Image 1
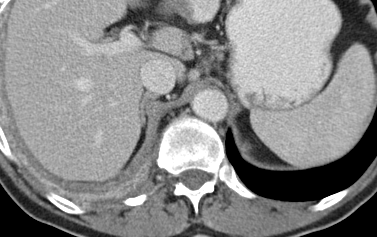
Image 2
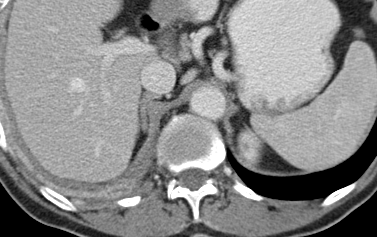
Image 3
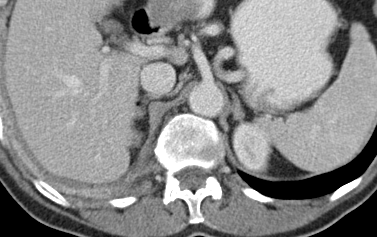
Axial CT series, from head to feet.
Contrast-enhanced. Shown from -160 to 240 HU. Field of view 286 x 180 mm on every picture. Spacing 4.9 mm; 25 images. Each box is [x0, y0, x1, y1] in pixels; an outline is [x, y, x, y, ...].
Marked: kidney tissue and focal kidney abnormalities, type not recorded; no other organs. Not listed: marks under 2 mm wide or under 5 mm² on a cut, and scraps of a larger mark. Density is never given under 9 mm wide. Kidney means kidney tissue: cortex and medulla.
The left kidney comes into view on image 2. Lesion of the left kidney, upper pole, 6 x 5 mm, seen on image 2, [242, 142, 250, 152].
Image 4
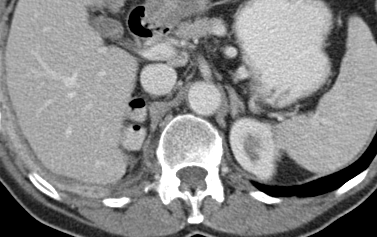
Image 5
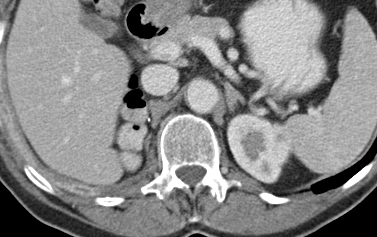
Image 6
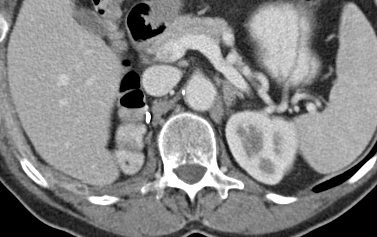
Image 5: left kidney [226, 113, 292, 185]. Lesion of the left kidney, lateral upper pole, 5 x 5 mm, on image 5 at [277, 134, 286, 142].
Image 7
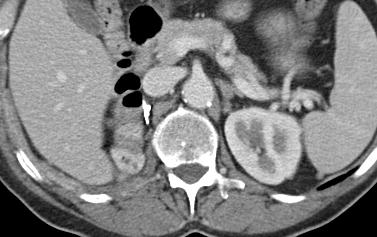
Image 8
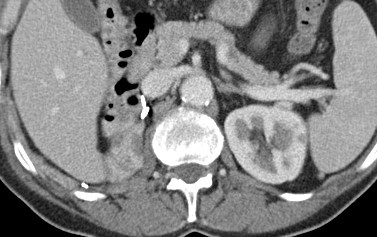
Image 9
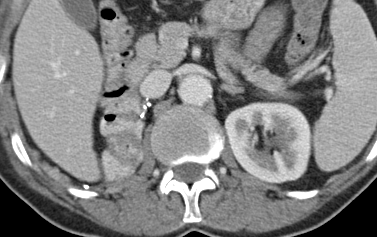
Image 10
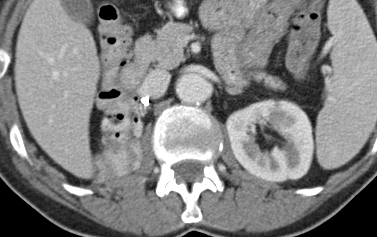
Image 10: left kidney [225, 98, 316, 185]. The left kidney has a lesion of 6 x 6 mm, lateral part, at the junction of the mid portion and upper pole, on image 8 at [297, 133, 306, 143]. Lesion of the left kidney, anterior mid portion, 5 x 4 mm, on image 10 at [274, 101, 280, 108].
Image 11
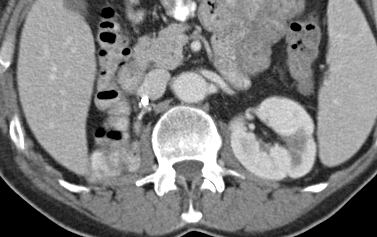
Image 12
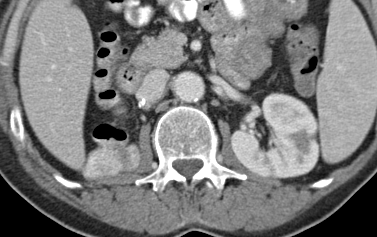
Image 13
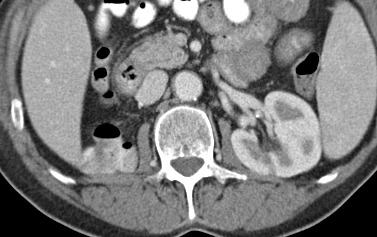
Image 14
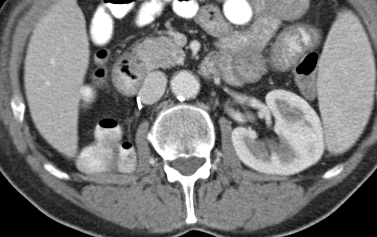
On image 13, left kidney [230, 89, 324, 180].
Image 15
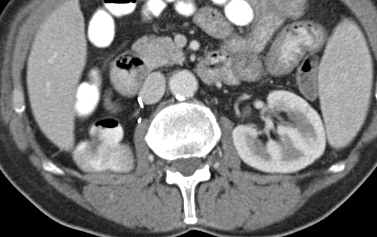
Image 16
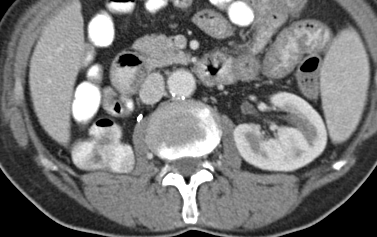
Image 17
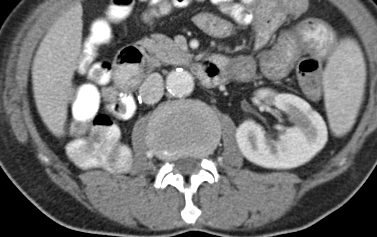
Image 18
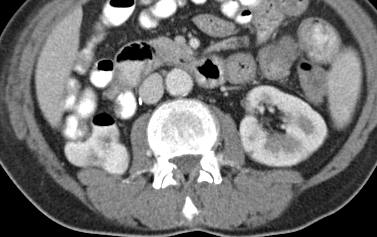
On image 17, left kidney [234, 86, 330, 172]. The left kidney has a lesion of 6 x 4 mm, anterolateral part, at the junction of the lower pole and mid portion, on image 15 at [305, 106, 310, 112].
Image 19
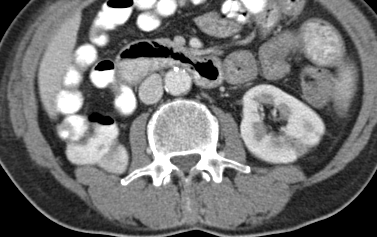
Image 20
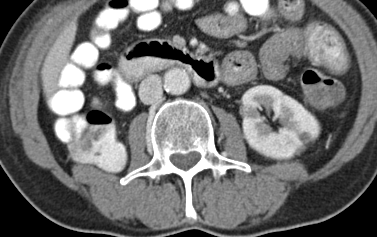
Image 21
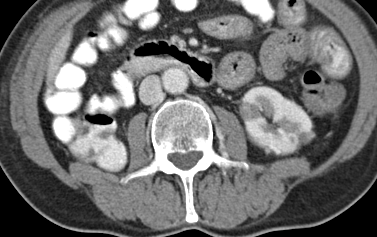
Image 19: left kidney outline [264, 84, 277, 87, 279, 90, 284, 91, 286, 94, 295, 97, 296, 99, 305, 104, 307, 107, 309, 107, 313, 112, 316, 113, 323, 122, 324, 133, 318, 144, 313, 146, 309, 150, 304, 143, 298, 142, 296, 144, 295, 149, 299, 158, 296, 159, 294, 162, 273, 163, 265, 161, 264, 159, 257, 157, 248, 149, 245, 145, 243, 137, 241, 136, 241, 121, 243, 120, 243, 97, 251, 88, 263, 86]. The left kidney has a lesion of 11 x 10 mm, posterolateral lower pole, seen on image 19, [294, 141, 310, 157]; attenuation near 70 HU, lower than the kidney tissue beside it (about 135 HU). 10 x 10 mm lesion of the left kidney, posterolateral lower pole, on images 20 to 21, widest on image 21 at [296, 131, 310, 146]; average density 30 HU, lower than the kidney tissue beside it (about 110 HU). Another lesion on the left continues beyond image 21.
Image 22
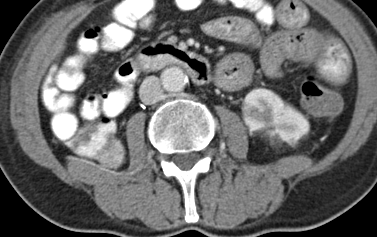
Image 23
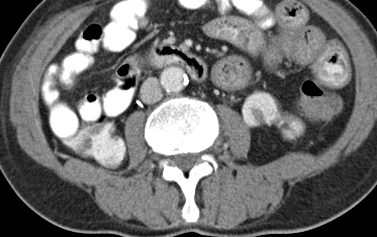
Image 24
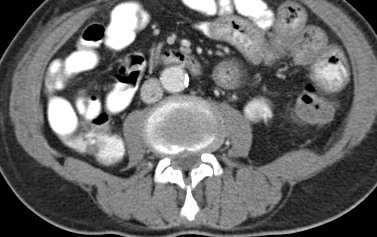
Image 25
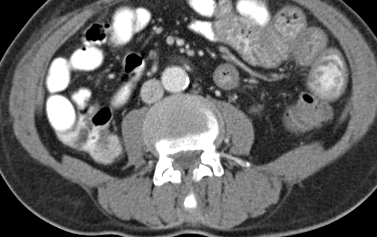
The left kidney has a lesion of 18 x 14 mm, medial lower pole, on images 20 to 22, widest on image 21 at [239, 100, 262, 122]; average density 65 HU, lower than the kidney tissue beside it (about 125 HU). Left kidney: last seen on image 24.
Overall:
There is no right kidney.
The left kidney measures about 12 cm from pole to pole (tissue volume about 230 mL), with eight marked lesions seen on these images.